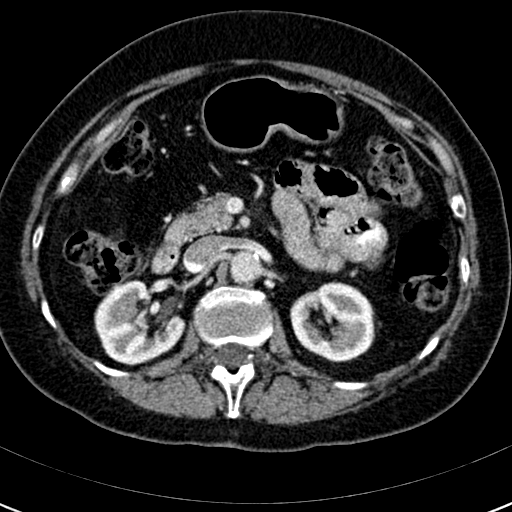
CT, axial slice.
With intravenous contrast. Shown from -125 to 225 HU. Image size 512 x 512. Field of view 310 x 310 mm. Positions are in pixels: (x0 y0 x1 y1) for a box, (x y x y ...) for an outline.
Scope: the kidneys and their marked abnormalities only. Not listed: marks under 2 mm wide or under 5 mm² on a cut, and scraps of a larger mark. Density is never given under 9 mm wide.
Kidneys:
Right kidney (95 279 186 366), at the level of its mid portion. The left renal parenchyma is at (289 282 374 364).
No focal abnormality is recorded in either kidney on this cut.